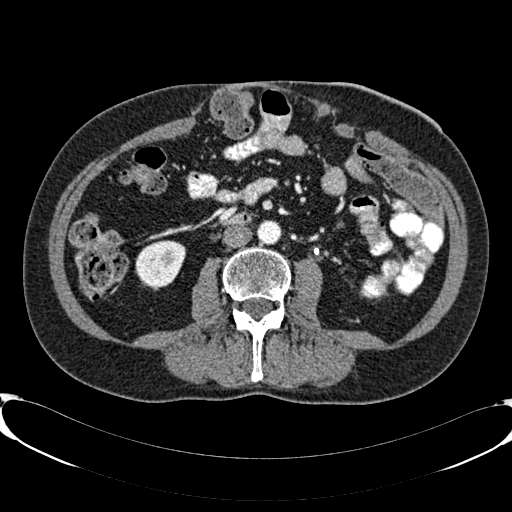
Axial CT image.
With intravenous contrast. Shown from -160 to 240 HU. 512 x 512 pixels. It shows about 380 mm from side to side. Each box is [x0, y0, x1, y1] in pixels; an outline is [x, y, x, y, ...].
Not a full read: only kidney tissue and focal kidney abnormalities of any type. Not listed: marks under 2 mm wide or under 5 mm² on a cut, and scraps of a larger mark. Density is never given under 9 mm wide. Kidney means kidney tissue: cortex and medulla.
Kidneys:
Right kidney tissue: outline [159, 241, 175, 241, 176, 243, 181, 244, 185, 247, 186, 255, 182, 267, 179, 270, 177, 278, 174, 280, 174, 282, 166, 287, 155, 288, 148, 286, 140, 279, 139, 275, 137, 274, 136, 261, 140, 252, 144, 248, 149, 247, 151, 244, 158, 243]; the slice crosses its lower third. No left kidney on this image.
The right kidney shows no marked lesion here.